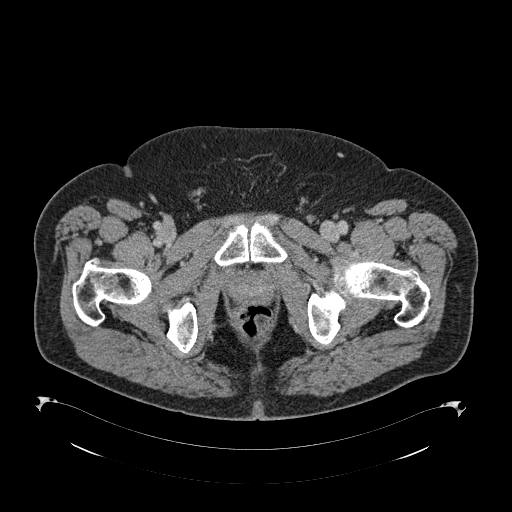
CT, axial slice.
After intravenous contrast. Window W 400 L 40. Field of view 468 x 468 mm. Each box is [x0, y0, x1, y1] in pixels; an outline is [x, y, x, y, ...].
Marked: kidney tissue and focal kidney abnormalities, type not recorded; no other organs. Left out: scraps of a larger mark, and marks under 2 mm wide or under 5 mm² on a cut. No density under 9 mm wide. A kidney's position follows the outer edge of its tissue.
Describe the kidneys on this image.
This slice is about 24 cm below the level of the kidneys and shows no kidney.